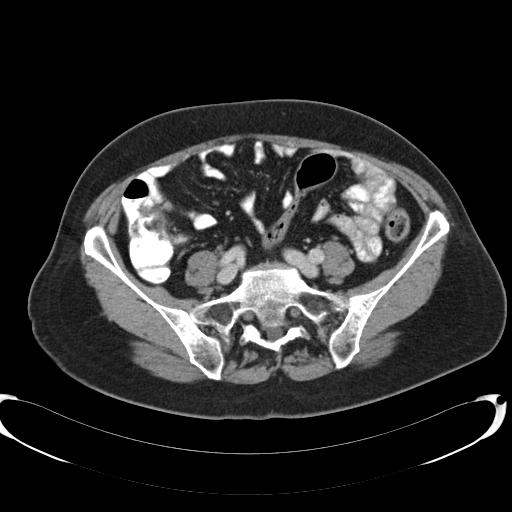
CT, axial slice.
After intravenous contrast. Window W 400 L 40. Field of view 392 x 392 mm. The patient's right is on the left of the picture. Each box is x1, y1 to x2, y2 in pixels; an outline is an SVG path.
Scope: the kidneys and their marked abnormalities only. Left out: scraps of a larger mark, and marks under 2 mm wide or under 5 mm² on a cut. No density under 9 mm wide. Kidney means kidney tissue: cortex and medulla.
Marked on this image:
No kidney is on this slice, which lies about 5 cm below the level of the kidneys.